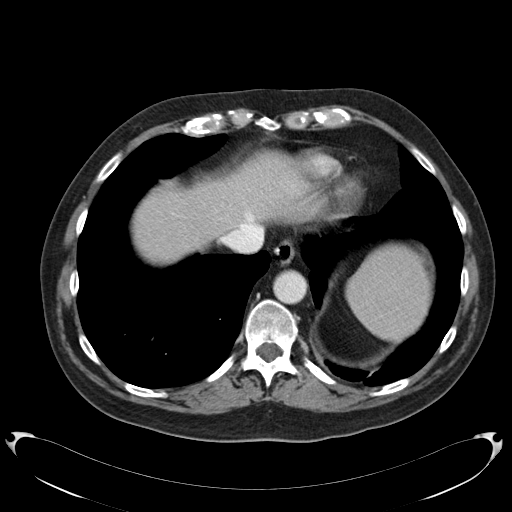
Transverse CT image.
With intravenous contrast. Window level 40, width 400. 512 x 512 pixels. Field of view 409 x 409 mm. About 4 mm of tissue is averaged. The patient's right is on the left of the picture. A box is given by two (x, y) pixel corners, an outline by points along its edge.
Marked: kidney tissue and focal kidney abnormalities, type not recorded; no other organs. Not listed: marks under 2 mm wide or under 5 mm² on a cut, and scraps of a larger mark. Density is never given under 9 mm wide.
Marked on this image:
The slice lies above the level of the kidneys, by less than 3 cm; no kidney tissue is cut.